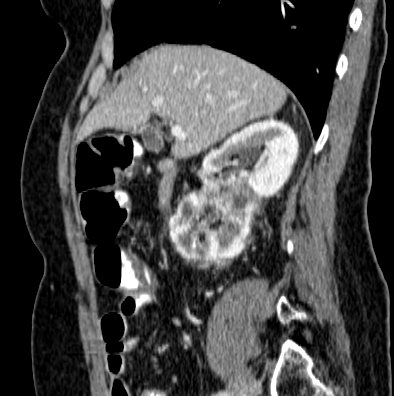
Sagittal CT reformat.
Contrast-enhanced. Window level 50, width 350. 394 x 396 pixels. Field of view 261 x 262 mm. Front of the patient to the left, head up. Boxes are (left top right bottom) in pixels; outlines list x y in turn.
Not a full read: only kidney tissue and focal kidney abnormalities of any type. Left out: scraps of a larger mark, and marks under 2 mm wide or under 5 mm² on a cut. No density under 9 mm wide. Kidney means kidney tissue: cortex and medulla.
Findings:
The right renal parenchyma is at (168 118 300 269).
No focal abnormality is marked in the right kidney on this image.